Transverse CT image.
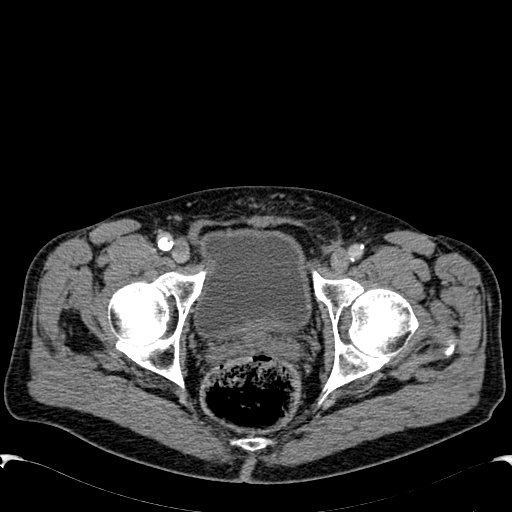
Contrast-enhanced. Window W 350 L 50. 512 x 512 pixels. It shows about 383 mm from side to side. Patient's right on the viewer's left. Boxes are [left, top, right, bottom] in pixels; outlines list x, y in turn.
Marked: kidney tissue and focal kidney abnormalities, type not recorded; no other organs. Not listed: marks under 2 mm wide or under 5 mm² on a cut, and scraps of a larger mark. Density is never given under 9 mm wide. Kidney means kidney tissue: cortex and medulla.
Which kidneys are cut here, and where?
This slice is roughly 17 cm below the level of the kidneys and shows no kidney.
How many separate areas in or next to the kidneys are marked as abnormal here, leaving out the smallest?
None.